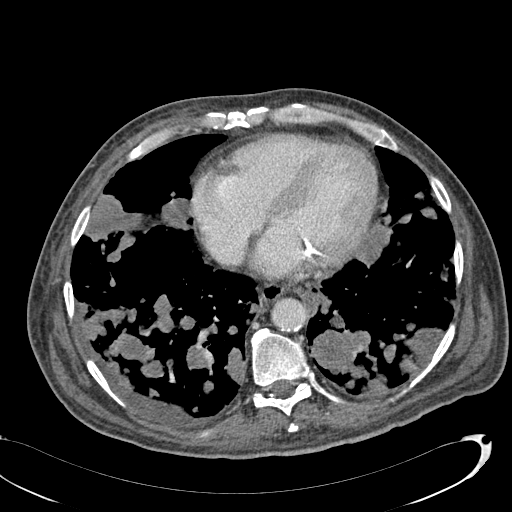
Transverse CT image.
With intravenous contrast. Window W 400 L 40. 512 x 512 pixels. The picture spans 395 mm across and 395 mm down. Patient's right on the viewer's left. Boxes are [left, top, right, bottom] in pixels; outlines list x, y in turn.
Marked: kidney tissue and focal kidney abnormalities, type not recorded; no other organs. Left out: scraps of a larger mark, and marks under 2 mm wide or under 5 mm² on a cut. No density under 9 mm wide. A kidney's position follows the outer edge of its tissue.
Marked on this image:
The slice lies above the level of the kidneys, by about 7 cm; no kidney tissue is cut.